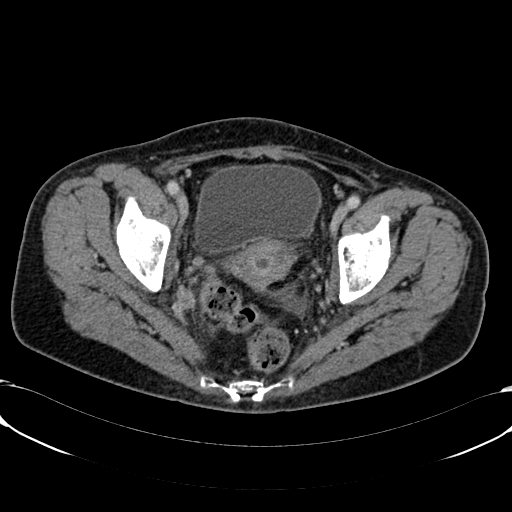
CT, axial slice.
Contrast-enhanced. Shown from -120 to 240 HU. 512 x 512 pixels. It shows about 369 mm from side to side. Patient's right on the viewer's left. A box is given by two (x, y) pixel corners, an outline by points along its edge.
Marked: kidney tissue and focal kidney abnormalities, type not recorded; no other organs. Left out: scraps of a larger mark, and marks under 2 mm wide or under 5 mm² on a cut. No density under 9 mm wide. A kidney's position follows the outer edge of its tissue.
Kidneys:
No kidney is on this slice, which lies roughly 13 cm below the level of the kidneys.